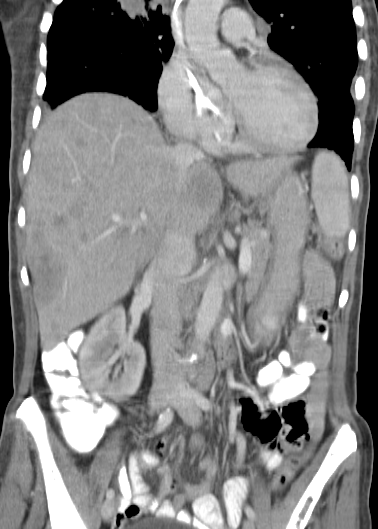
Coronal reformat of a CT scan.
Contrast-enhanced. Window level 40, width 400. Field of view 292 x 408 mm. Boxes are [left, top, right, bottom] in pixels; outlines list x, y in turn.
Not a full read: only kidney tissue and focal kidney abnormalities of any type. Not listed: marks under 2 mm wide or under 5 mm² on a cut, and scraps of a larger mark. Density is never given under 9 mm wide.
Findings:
The right renal parenchyma is at [78, 304, 147, 404]. No left kidney on this image.